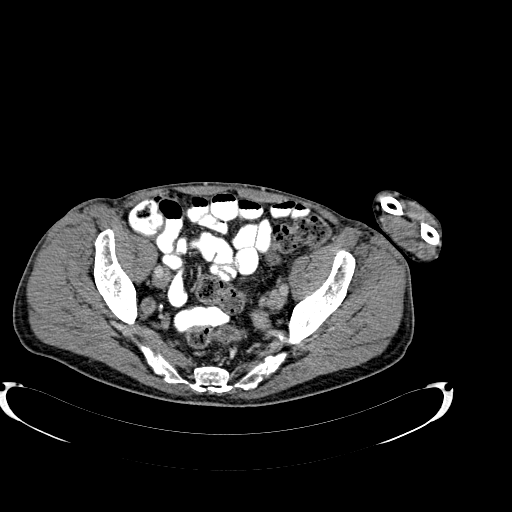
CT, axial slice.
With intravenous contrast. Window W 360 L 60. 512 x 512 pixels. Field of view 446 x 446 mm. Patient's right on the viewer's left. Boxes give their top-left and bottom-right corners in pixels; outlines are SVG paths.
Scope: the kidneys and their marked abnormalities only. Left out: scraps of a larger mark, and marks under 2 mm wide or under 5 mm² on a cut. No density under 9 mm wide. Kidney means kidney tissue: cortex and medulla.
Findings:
The slice lies below the level of the kidneys, by about 11 cm; no kidney tissue is cut.